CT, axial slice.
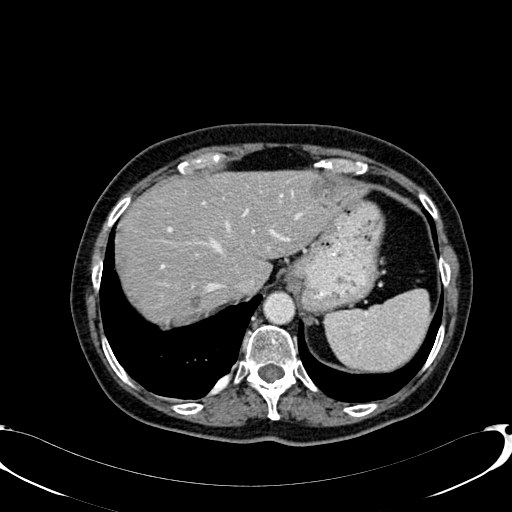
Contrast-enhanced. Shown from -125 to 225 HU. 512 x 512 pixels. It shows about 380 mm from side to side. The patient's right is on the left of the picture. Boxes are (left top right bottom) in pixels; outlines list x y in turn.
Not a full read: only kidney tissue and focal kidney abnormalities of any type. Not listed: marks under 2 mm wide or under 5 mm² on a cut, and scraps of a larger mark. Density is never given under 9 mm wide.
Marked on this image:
This slice is about 3 cm above the level of the kidneys and shows no kidney.